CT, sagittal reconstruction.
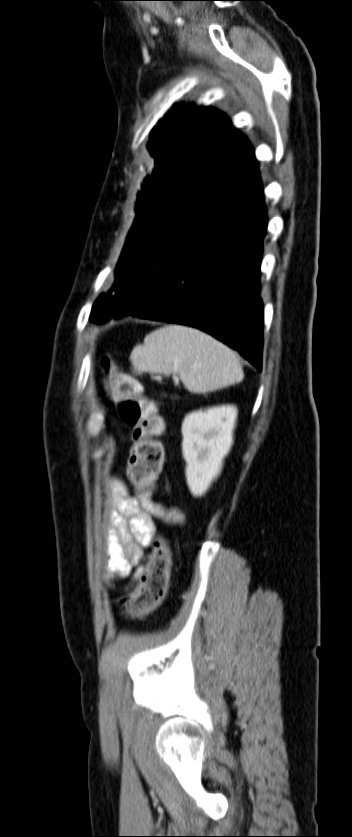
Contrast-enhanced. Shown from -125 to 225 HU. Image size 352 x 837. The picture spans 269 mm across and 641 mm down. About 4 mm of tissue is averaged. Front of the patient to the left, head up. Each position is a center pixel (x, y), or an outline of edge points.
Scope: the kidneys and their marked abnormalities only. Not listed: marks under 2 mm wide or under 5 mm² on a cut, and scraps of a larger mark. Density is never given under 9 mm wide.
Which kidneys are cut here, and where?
Left kidney tissue: outline (220, 406) (233, 406) (237, 410) (236, 426) (233, 433) (233, 443) (222, 463) (220, 473) (213, 481) (206, 493) (201, 496) (195, 496) (191, 492) (186, 478) (186, 463) (182, 451) (182, 424) (186, 417) (191, 413) (205, 411).
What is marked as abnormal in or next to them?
The left kidney shows no marked abnormality here.